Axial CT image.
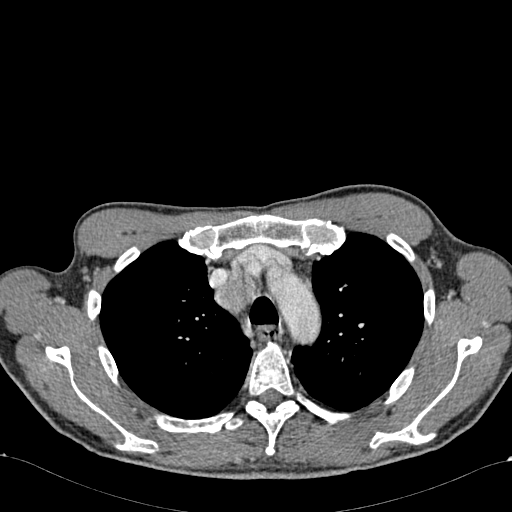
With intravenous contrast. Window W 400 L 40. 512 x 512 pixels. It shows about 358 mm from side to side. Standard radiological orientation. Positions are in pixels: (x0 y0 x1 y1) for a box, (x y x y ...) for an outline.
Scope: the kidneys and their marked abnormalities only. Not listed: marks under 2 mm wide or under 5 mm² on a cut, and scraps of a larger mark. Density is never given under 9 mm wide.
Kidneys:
This slice is about 21 cm above the level of the kidney and shows no kidney.